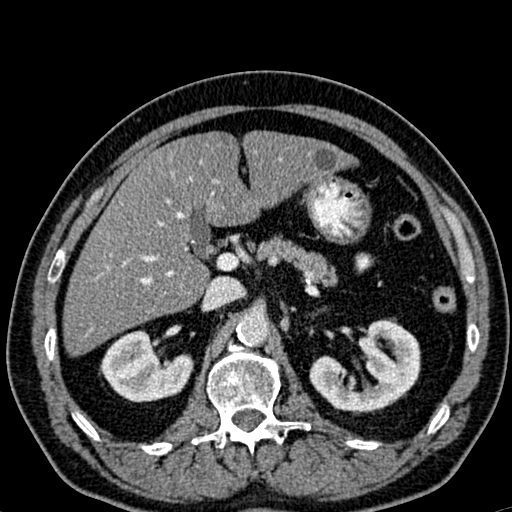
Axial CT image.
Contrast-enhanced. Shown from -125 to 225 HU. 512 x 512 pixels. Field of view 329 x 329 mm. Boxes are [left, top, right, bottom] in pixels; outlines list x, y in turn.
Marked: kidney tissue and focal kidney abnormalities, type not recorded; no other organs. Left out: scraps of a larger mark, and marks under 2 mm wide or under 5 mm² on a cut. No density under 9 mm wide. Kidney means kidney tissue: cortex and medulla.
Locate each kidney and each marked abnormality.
The right renal parenchyma is at [100, 329, 195, 403]; the slice crosses its interpolar region. Left kidney [309, 320, 423, 413], at the level of its interpolar region.
No lesion is recorded in either kidney on this cut.